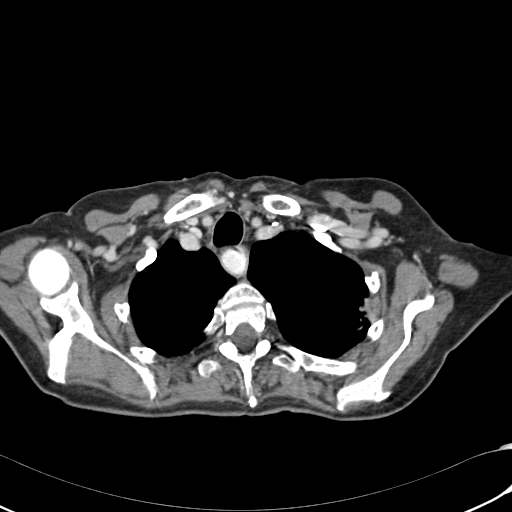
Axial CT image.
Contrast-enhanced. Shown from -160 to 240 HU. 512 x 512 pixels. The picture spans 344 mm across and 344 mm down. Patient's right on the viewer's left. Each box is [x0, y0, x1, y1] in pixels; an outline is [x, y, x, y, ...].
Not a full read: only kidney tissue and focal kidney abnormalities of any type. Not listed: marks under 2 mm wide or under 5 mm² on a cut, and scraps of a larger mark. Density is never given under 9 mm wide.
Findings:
No kidney is on this slice, which lies about 21 cm above the level of the kidneys.